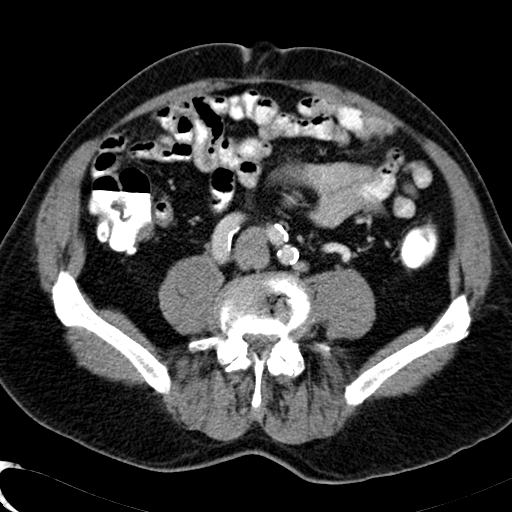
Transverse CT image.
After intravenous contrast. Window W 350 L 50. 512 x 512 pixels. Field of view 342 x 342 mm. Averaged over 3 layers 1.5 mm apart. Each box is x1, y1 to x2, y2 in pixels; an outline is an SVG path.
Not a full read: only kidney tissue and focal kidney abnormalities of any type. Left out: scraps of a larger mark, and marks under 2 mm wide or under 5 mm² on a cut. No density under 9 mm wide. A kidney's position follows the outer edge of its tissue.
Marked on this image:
This slice is less than 3 cm below the level of the kidneys and shows no kidney.